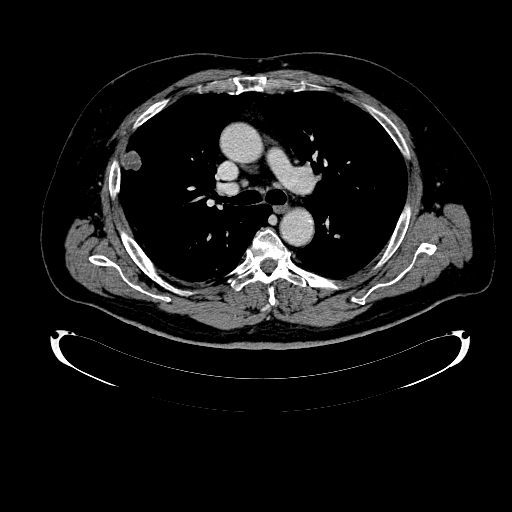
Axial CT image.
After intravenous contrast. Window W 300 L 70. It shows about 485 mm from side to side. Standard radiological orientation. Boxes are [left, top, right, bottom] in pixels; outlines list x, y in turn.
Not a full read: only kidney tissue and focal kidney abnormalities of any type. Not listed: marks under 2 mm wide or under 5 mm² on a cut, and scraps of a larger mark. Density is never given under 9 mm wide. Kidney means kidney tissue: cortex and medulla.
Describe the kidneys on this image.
No kidney is on this slice, which lies about 17 cm above the level of the kidneys.